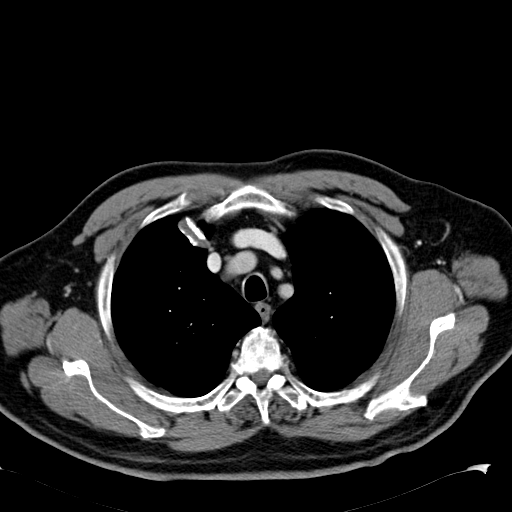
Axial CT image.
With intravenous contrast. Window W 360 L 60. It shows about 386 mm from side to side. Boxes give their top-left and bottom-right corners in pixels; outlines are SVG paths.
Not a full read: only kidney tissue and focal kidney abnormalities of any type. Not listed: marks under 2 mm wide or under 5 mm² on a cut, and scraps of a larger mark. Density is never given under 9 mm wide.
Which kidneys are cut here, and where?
The slice lies above the level of the kidney, by roughly 26 cm; no kidney tissue is cut.
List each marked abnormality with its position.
None.